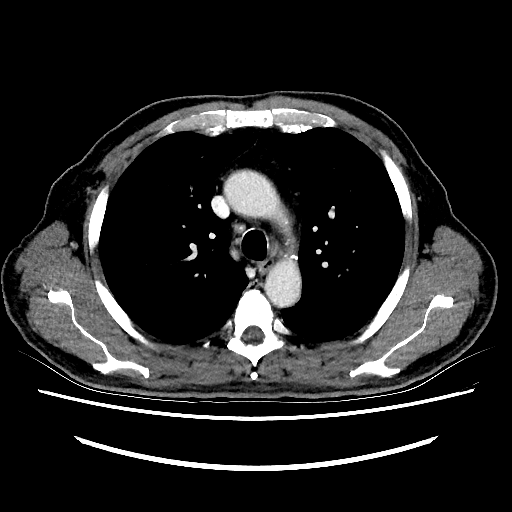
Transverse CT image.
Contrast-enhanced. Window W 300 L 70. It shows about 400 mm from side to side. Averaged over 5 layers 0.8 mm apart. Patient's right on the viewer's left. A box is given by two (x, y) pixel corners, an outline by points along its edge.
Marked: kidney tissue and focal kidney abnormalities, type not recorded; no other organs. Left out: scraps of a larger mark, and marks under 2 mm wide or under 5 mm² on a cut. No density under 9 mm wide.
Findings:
This slice is about 16 cm above the level of the kidneys and shows no kidney.